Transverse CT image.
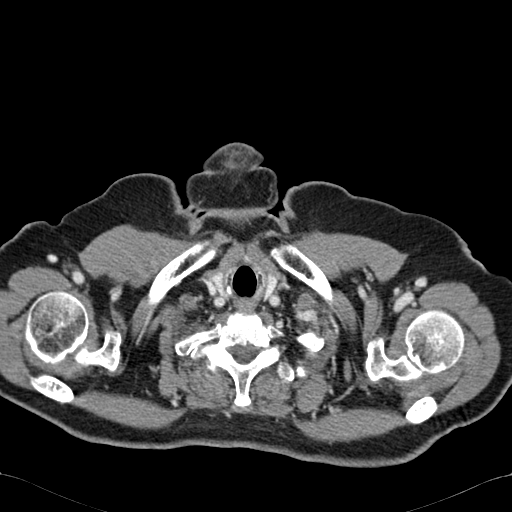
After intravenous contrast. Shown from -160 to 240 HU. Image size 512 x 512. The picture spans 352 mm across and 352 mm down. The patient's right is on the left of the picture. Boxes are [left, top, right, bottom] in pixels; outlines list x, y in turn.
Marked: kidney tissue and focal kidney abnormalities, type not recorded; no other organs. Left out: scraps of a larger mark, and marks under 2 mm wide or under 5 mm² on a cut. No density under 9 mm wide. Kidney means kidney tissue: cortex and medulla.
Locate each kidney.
The slice lies above the level of the kidney, by roughly 26 cm; no kidney tissue is cut.
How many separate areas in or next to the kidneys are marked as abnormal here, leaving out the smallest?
None.